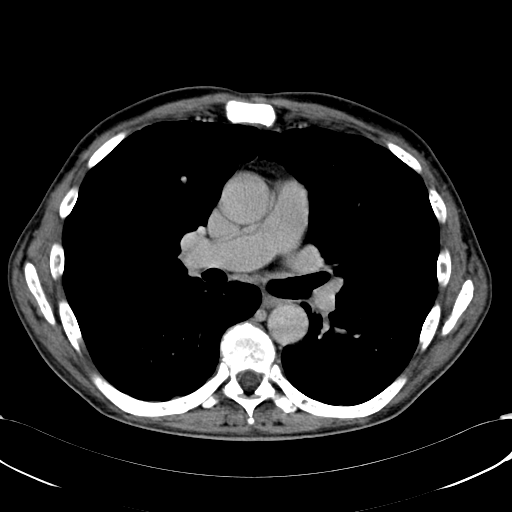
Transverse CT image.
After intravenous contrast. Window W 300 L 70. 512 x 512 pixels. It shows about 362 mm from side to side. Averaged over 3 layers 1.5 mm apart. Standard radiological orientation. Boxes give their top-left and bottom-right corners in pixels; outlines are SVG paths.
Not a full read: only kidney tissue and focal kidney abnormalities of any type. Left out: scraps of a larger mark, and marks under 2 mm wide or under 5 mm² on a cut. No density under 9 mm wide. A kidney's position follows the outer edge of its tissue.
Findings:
This slice is roughly 15 cm above the level of the kidneys and shows no kidney.